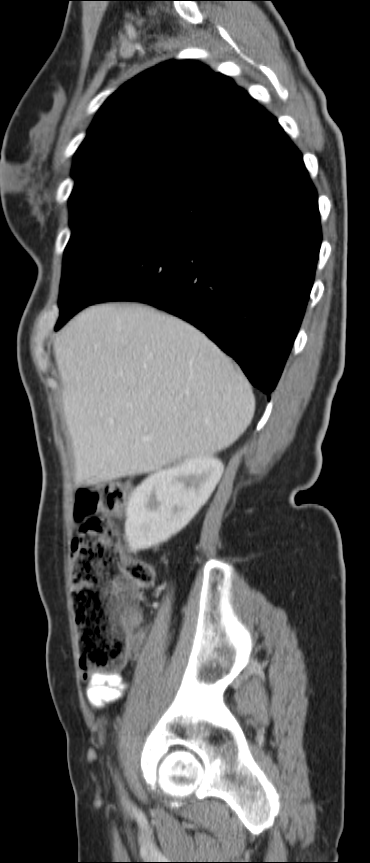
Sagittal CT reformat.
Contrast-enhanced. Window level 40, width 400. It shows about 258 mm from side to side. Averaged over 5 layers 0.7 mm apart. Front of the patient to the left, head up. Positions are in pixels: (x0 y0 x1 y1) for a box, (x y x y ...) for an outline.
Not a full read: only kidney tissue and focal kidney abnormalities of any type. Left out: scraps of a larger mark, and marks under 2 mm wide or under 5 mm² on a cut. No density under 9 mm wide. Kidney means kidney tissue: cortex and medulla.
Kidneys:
Right kidney tissue: (123 453 225 551).